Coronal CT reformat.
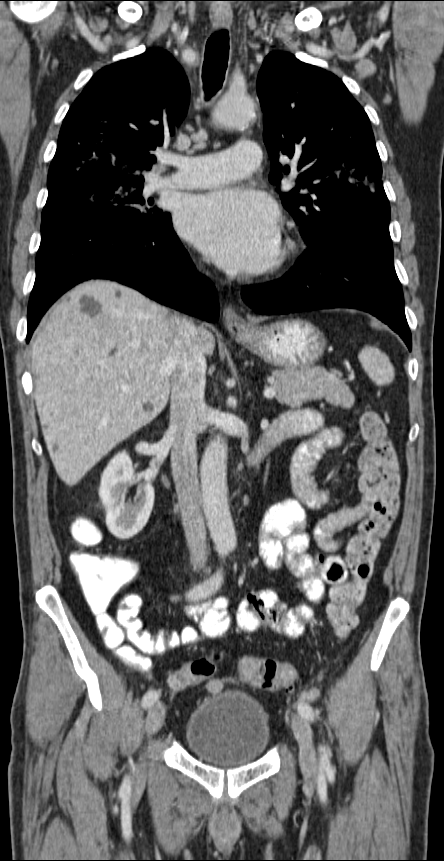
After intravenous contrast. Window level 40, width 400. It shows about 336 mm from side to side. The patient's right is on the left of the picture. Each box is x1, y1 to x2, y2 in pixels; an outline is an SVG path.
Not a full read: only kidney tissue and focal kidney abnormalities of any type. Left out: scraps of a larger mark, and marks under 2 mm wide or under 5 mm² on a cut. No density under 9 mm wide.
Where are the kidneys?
Right kidney x1=97 y1=451 x2=157 y2=542. The left kidney is barely touched by this cut.
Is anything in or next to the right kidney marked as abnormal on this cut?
None to list on this cut.
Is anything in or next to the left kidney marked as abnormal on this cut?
None to list on this cut.